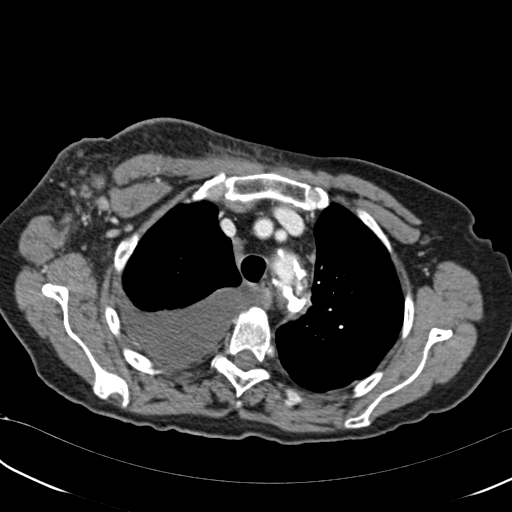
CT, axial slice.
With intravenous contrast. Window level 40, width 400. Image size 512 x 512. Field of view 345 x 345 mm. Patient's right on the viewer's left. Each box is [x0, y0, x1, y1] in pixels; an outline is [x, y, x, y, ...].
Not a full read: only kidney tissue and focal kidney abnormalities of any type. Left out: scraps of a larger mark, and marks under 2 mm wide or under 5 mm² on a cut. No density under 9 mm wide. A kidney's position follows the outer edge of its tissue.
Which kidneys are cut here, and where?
This slice is about 20 cm above the level of the kidney and shows no kidney.
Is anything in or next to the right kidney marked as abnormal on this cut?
No.
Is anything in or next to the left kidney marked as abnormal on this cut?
No.